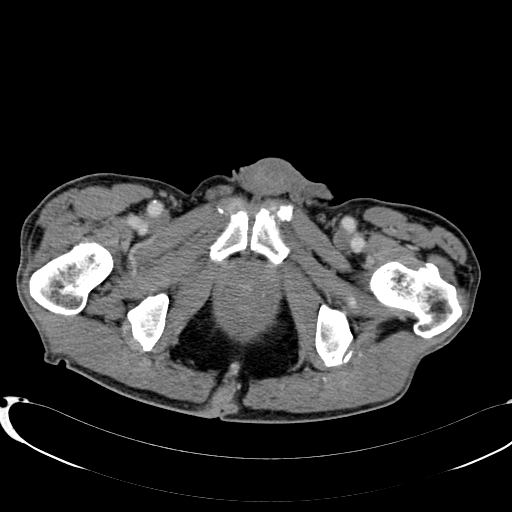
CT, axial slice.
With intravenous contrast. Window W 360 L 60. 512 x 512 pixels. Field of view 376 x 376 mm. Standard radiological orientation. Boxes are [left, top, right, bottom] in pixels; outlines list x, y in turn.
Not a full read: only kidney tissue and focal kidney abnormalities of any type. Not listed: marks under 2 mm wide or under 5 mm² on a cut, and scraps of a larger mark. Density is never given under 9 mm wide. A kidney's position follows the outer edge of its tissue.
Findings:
The slice lies below the level of the kidneys, by roughly 22 cm; no kidney tissue is cut.